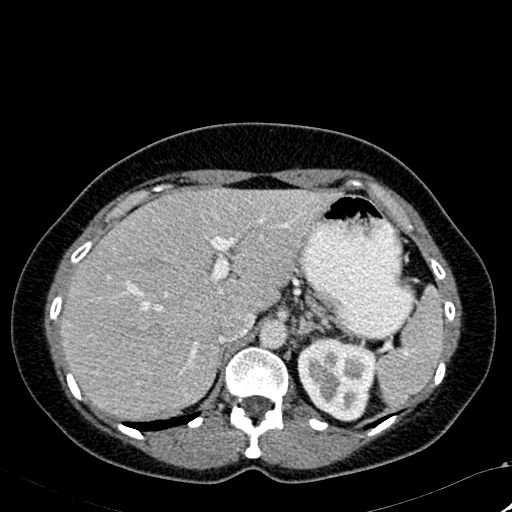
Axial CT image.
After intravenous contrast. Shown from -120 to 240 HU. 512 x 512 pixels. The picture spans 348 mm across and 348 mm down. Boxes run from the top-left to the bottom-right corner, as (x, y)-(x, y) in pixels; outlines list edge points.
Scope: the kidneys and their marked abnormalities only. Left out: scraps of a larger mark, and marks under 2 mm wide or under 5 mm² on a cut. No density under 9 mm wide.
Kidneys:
No right kidney on this image. Left kidney tissue: outline (321, 341) (330, 341) (341, 345) (359, 346) (370, 353) (374, 359) (374, 380) (373, 383) (367, 389) (368, 399) (365, 409) (361, 416) (353, 421) (342, 421) (341, 419) (331, 415) (322, 409) (312, 399) (305, 387) (303, 387) (303, 384) (301, 382) (298, 371) (300, 354) (304, 349) (310, 345); the slice crosses its upper pole.
No focal abnormality is marked in the left kidney on this image.